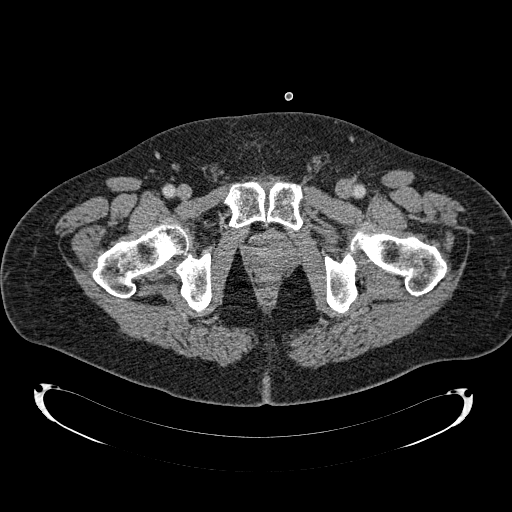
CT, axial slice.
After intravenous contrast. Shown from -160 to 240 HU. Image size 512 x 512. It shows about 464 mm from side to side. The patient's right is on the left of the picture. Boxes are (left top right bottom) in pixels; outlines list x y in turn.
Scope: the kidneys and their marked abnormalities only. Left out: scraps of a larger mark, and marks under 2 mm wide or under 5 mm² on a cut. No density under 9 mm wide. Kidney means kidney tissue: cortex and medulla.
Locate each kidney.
No kidney is on this slice, which lies roughly 21 cm below the level of the kidneys.
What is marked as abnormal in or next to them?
None.